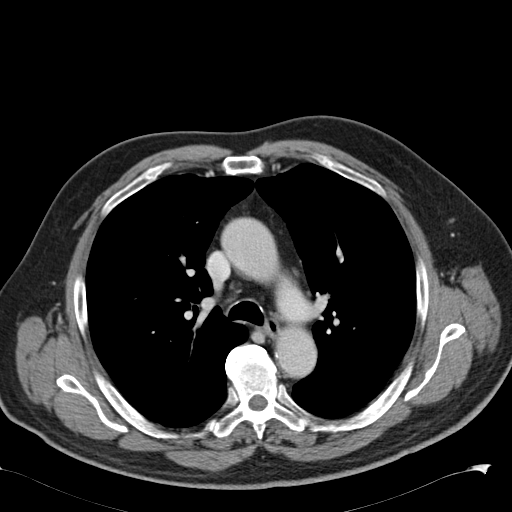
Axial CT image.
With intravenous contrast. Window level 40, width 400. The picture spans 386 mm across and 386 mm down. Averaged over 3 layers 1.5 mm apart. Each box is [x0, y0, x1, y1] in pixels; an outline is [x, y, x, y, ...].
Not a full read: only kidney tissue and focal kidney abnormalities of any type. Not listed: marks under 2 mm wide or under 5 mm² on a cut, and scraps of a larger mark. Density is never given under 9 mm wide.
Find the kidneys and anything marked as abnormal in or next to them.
The slice lies above the level of the kidney, by roughly 21 cm; no kidney tissue is cut.